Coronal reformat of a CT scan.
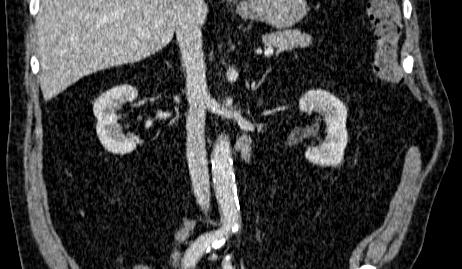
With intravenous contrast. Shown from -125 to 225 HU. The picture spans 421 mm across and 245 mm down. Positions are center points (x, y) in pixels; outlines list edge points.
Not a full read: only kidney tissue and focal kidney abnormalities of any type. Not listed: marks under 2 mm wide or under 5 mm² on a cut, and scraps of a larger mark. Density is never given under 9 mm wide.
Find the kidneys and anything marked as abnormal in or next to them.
Right kidney tissue: outline (121, 84) (130, 84) (138, 91) (136, 99) (122, 104) (116, 112) (120, 117) (117, 122) (124, 126) (119, 129) (121, 130) (123, 135) (132, 138) (136, 145) (133, 152) (126, 153) (124, 155) (115, 155) (113, 153) (110, 153) (99, 140) (96, 130) (98, 120) (93, 115) (93, 106) (101, 94). Left kidney tissue: outline (315, 89) (323, 89) (329, 94) (332, 94) (342, 101) (345, 104) (348, 113) (346, 118) (348, 140) (344, 150) (345, 153) (340, 162) (335, 166) (314, 165) (304, 156) (304, 152) (306, 152) (308, 148) (315, 148) (324, 142) (327, 131) (324, 118) (319, 112) (303, 112) (300, 110) (302, 94) (313, 91).
No focal abnormality is marked in either kidney on this image.